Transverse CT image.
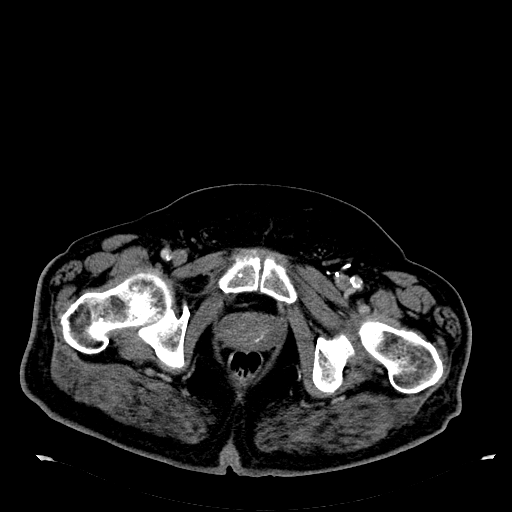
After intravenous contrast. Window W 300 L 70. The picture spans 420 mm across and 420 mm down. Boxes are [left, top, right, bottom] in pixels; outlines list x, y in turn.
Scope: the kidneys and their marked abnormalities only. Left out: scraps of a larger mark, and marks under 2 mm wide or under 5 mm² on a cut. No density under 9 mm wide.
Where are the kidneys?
No kidney is on this slice, which lies roughly 21 cm below the level of the kidneys.
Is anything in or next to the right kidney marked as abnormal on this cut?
No.
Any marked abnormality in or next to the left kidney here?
No.